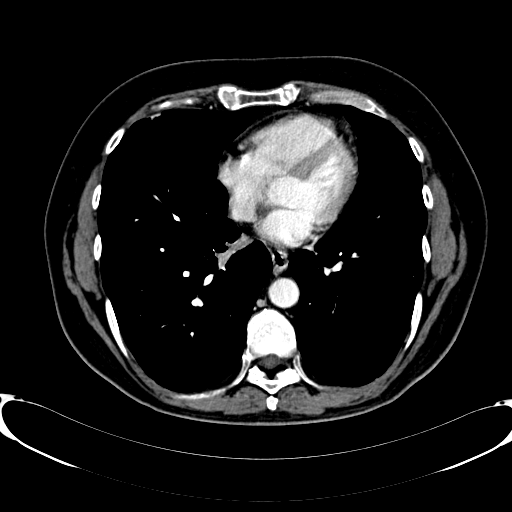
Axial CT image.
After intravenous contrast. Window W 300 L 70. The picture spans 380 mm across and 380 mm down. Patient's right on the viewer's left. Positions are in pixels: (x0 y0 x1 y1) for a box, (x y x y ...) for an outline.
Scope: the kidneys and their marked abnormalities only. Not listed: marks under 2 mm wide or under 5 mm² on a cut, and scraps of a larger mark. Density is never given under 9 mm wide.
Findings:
The slice lies above the level of the kidneys, by roughly 12 cm; no kidney tissue is cut.